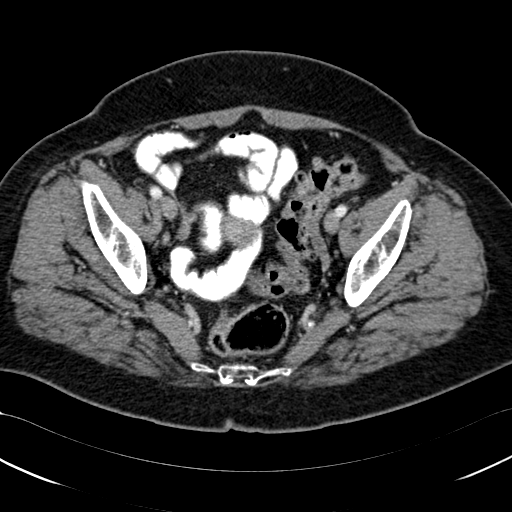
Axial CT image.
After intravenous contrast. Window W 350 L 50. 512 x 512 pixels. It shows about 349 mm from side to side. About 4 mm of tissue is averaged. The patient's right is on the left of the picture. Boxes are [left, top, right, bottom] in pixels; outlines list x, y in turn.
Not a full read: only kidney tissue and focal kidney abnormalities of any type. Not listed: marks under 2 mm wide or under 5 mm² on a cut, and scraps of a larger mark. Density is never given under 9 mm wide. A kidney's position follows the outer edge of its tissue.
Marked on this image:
No kidney is on this slice, which lies about 12 cm below the level of the kidneys.